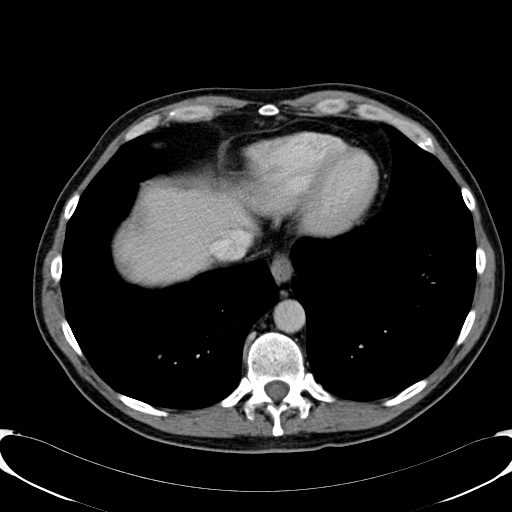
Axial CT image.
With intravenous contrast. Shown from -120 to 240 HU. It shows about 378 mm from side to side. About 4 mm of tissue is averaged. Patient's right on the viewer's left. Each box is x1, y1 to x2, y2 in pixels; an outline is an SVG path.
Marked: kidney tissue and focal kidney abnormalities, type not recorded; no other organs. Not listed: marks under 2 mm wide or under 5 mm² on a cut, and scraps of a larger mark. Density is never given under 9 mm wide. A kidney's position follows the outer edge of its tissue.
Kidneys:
No kidney is on this slice, which lies roughly 6 cm above the level of the kidney.